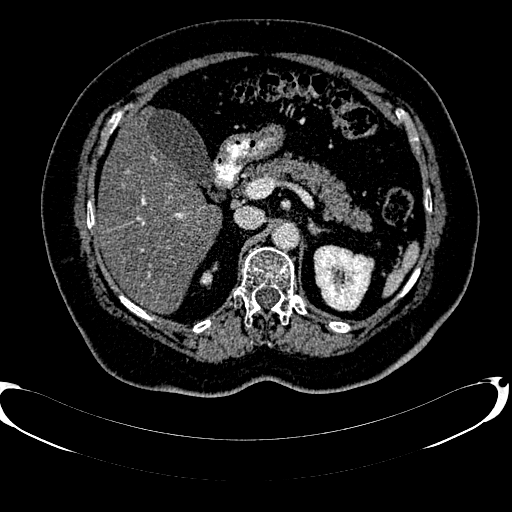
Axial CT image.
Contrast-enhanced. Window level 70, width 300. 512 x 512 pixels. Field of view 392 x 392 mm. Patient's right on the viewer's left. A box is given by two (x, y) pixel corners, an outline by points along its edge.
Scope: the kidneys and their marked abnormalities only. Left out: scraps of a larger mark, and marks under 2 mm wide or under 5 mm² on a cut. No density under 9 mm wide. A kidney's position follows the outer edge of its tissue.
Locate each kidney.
Right kidney tissue: (200, 270)-(213, 286). Left kidney tissue: outline (324, 246) (337, 246) (338, 248) (346, 249) (347, 251) (353, 253) (354, 255) (360, 255) (368, 259) (372, 259) (374, 261) (374, 267) (370, 277) (370, 283) (368, 284) (366, 293) (360, 300) (357, 309) (353, 311) (336, 310) (335, 308) (329, 306) (327, 301) (321, 295) (320, 288) (317, 286) (314, 265) (314, 251) (315, 252) (317, 249) (322, 248), cut through its upper pole.
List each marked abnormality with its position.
No focal abnormality is marked in either kidney on this image.